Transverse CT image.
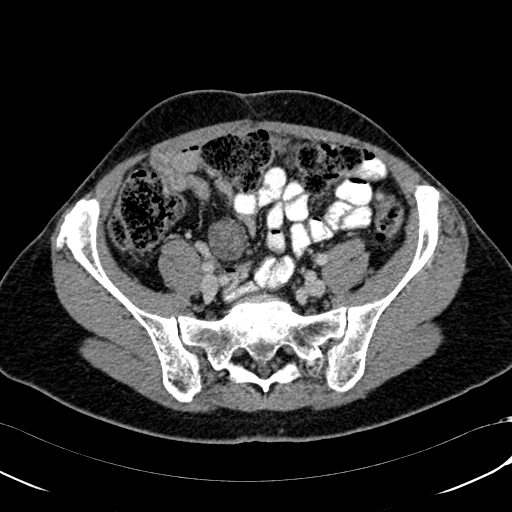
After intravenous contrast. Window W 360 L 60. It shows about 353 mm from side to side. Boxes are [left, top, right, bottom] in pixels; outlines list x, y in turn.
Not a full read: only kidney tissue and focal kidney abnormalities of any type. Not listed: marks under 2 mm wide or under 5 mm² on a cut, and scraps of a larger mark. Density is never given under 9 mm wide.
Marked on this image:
No kidney is on this slice, which lies roughly 7 cm below the level of the kidneys.